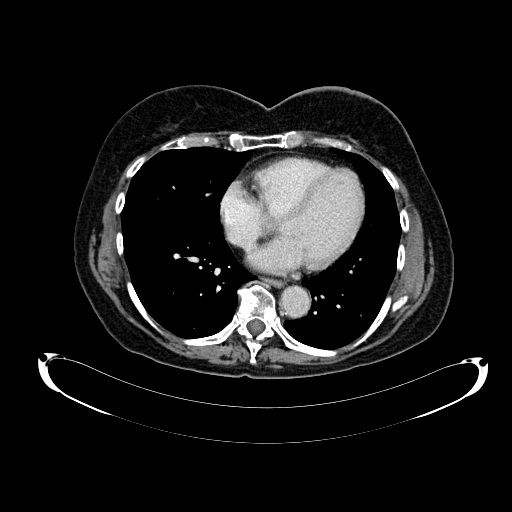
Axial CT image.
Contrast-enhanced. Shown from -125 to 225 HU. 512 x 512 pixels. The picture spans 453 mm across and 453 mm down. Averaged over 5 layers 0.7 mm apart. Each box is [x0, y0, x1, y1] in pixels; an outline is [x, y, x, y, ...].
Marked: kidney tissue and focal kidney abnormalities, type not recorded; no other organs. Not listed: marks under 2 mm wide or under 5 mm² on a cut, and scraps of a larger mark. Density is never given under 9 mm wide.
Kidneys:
This slice is about 9 cm above the level of the kidneys and shows no kidney.